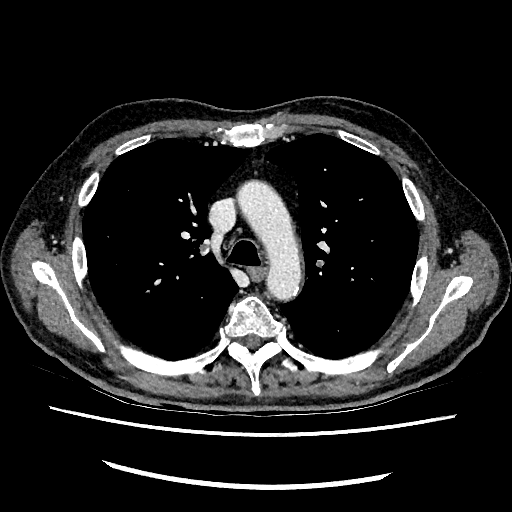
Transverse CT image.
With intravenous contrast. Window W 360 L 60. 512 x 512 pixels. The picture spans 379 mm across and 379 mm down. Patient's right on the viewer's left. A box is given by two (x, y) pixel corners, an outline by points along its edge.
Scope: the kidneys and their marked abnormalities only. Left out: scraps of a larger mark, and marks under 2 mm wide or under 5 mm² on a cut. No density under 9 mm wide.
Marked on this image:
The slice lies above the level of the kidneys, by about 19 cm; no kidney tissue is cut.